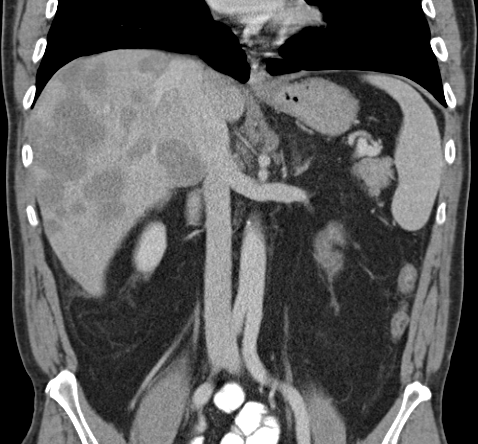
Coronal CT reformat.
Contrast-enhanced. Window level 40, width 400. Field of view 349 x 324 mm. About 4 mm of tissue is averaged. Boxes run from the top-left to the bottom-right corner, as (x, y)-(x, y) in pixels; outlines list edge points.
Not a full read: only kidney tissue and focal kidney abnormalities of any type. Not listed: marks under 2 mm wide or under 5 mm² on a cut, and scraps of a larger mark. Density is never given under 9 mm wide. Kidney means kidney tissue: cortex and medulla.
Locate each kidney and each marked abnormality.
Right kidney tissue: outline (151, 223) (160, 223) (164, 226) (166, 231) (166, 249) (158, 265) (151, 272) (144, 274) (138, 271) (135, 266) (134, 253) (137, 248) (141, 234) (145, 228). Left kidney tissue: outline (331, 224) (334, 224) (341, 229) (342, 236) (344, 238) (344, 243) (334, 243) (331, 247) (335, 253) (338, 253) (341, 256) (341, 266) (338, 271) (335, 273) (328, 271) (319, 263) (316, 258) (316, 247) (315, 246) (319, 234).
No focal lesion is recorded in either kidney on this cut.